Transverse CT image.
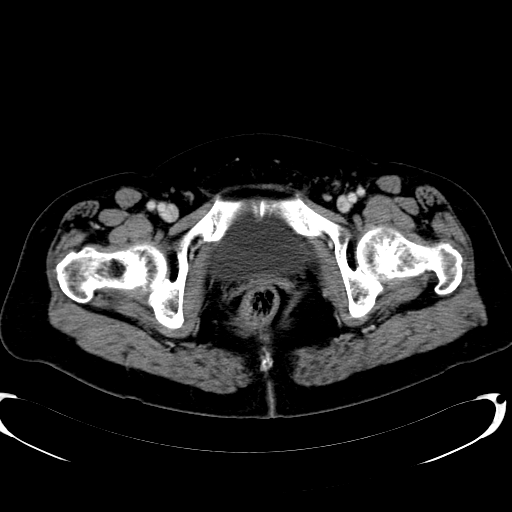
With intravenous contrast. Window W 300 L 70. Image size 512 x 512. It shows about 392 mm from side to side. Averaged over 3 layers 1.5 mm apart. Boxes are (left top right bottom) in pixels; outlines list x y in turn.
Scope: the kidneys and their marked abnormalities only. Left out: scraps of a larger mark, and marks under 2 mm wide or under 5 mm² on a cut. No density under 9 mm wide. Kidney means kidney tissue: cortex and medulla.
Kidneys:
The slice lies below the level of the kidneys, by about 18 cm; no kidney tissue is cut.